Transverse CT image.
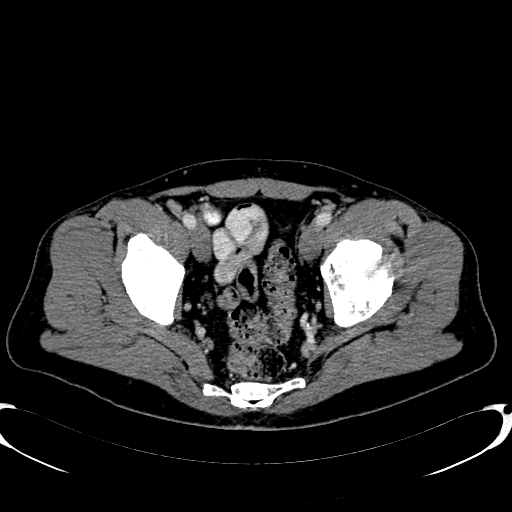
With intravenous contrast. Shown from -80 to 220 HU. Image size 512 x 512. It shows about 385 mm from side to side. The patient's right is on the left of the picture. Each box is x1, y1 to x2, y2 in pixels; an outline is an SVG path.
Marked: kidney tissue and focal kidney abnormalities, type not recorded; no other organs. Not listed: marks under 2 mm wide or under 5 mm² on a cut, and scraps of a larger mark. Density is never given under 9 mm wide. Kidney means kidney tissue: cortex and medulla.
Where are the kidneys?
No kidney is on this slice, which lies roughly 13 cm below the level of the kidneys.
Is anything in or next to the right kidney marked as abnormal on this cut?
No.
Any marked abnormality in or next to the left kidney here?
No.